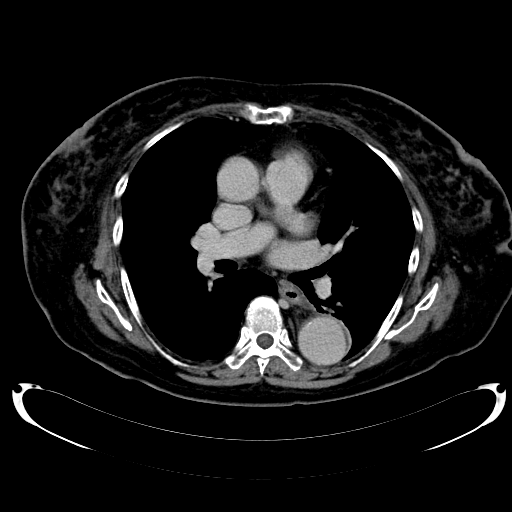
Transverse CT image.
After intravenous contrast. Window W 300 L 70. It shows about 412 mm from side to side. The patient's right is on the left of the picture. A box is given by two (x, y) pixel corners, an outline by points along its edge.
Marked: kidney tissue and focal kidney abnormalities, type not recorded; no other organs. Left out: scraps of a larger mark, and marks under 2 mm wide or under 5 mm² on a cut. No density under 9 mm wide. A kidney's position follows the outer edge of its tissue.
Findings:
No kidney is on this slice, which lies roughly 14 cm above the level of the kidneys.